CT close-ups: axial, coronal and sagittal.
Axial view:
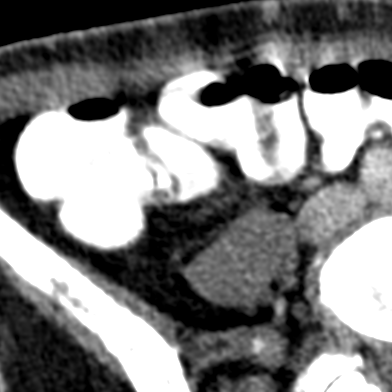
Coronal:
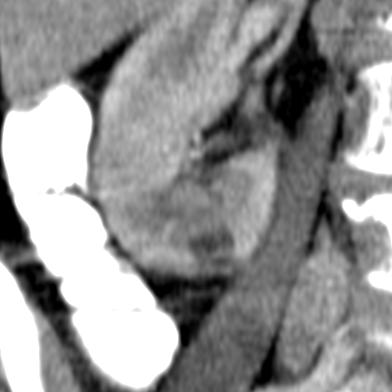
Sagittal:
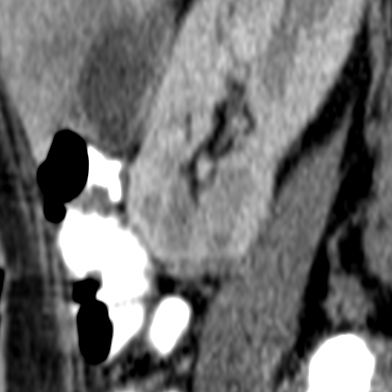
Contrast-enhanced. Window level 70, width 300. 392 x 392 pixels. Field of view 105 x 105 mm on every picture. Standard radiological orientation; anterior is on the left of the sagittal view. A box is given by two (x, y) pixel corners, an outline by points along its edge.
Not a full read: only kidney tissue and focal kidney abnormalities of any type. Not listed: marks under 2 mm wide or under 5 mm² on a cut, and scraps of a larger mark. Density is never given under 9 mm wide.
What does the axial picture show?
No right kidney tissue is outlined on this cut, only the abnormality.
| Finding and side | Description | Size on this cut | Attenuation | Position |
|---|---|---|---|---|
| abnormality, right kidney | - | 10 x 3 mm | - | outline (223, 198) (239, 198) (241, 200) (245, 201) (250, 206) (250, 209) (213, 209) (212, 208) (217, 201) (219, 201) |
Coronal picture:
The right renal parenchyma is at (92, 0)-(279, 279).
| Finding and side | Description | Size on this cut | Attenuation | Position |
|---|---|---|---|---|
| abnormality, right kidney | lower pole | 11 x 10 mm | - | outline (221, 231) (227, 231) (231, 239) (231, 251) (229, 255) (218, 263) (205, 264) (198, 262) (195, 257) (193, 249) (193, 242) (196, 237) (201, 235) (215, 235) |
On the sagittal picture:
The right renal parenchyma is at (125, 0)-(367, 281) (partly outside the picture).